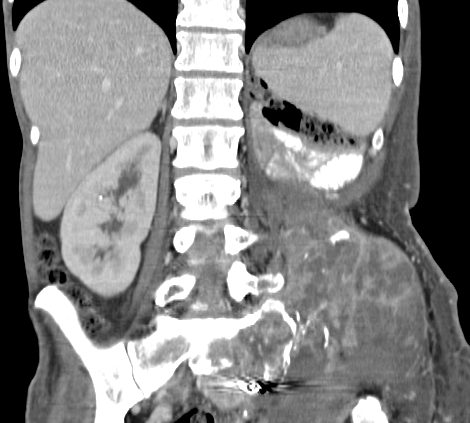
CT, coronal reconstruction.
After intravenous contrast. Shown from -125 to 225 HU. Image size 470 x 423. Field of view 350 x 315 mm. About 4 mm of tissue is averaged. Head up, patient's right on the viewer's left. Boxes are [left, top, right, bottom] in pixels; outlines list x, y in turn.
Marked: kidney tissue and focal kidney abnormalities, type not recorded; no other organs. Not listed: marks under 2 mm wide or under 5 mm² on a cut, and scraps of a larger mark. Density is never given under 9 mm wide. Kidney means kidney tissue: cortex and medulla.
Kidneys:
Right kidney [59, 131, 163, 297]. There is no left kidney.
No focal abnormality is marked in the right kidney on this image.